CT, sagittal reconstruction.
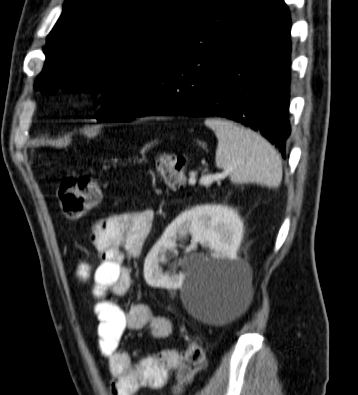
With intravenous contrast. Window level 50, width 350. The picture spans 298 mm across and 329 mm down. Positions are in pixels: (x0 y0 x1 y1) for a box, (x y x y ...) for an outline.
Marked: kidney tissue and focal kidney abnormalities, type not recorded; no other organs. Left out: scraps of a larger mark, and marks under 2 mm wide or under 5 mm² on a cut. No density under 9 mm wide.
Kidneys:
Left kidney tissue: outline (208 204 230 206 236 211 243 222 242 223 244 231 240 245 237 250 239 259 231 259 227 257 216 258 208 256 210 252 201 244 192 241 188 235 181 235 179 240 165 253 160 263 164 272 174 275 178 274 180 272 183 274 184 277 182 280 181 289 163 289 150 285 146 281 144 275 144 265 149 251 161 237 168 225 175 218 181 215 184 211 187 211 195 206).
The left kidney has a lesion of 69 x 67 mm, outline (190 251 198 252 201 255 214 256 217 258 229 257 233 259 241 258 249 260 251 267 253 269 252 301 247 311 236 321 233 321 223 326 208 326 188 315 181 302 180 290 182 279 184 277 182 274 181 263); mean about 5 HU, close to water in density, darker than the nearby kidney tissue (about 105 HU).